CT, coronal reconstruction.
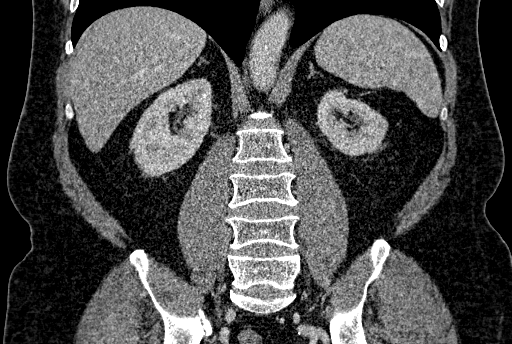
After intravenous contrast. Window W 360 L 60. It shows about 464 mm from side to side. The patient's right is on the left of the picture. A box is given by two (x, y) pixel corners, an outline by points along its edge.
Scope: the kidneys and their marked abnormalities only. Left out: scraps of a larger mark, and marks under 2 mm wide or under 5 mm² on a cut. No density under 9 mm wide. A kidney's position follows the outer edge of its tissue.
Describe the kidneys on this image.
Right kidney tissue: (128, 77)-(214, 178). Left kidney tissue: (315, 88)-(391, 158).
No focal abnormality is recorded in either kidney on this cut.